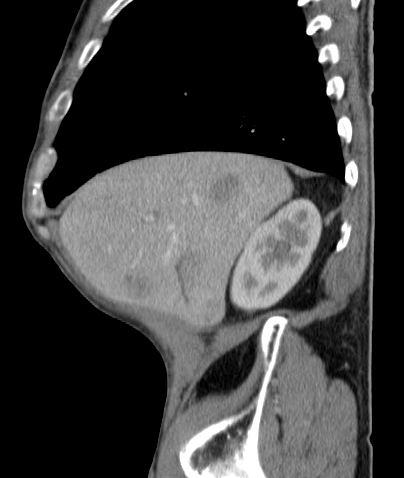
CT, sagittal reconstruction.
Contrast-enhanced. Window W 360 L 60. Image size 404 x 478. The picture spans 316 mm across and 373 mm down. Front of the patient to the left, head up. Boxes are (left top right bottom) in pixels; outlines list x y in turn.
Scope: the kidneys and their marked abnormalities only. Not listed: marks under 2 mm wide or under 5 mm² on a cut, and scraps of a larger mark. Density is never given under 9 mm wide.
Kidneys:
Right kidney tissue: outline (297 199 305 199 312 202 321 218 321 235 316 249 310 259 307 269 293 288 284 297 274 304 264 309 254 311 245 311 239 309 233 303 231 298 231 283 236 265 239 261 240 255 244 250 246 242 259 226 265 223 268 219 270 219 287 204).
No focal lesion is recorded in the right kidney on this cut.